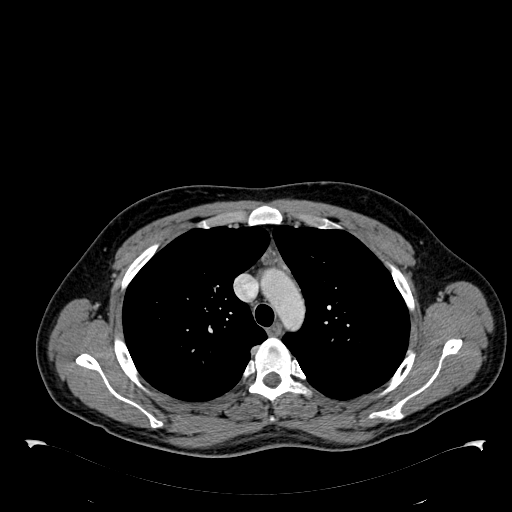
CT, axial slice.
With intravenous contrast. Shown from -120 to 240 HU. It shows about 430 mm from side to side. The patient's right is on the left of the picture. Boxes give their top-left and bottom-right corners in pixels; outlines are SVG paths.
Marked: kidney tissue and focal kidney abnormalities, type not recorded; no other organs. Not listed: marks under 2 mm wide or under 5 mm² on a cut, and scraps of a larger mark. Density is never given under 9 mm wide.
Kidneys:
The slice lies above the level of the kidneys, by roughly 20 cm; no kidney tissue is cut.